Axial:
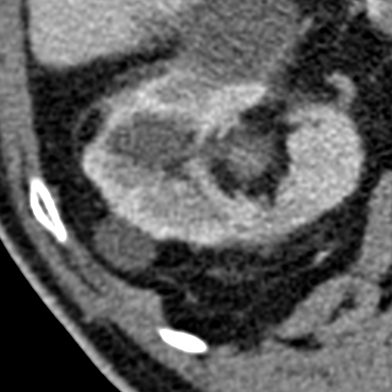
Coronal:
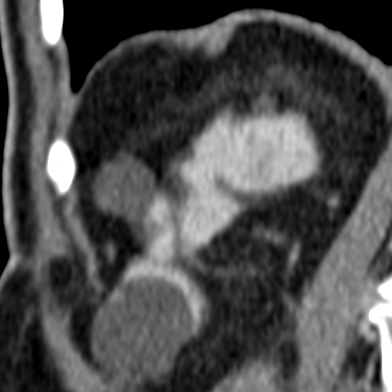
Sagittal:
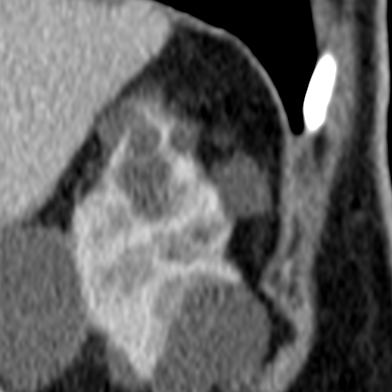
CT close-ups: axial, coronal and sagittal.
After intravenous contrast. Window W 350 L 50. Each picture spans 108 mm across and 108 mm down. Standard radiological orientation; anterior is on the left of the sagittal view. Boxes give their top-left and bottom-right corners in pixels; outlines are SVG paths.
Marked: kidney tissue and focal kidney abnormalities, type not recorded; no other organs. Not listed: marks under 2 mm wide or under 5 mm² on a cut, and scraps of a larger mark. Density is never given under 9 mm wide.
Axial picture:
Right kidney tissue: outline M172 55L185 71L195 72L199 75H214L217 78H266L268 81L264 96L242 109L233 118L217 125H201L196 130V160L199 163V172L211 187H214L229 199H235L238 202L260 209L272 205L286 191L292 179L293 150L299 134V125L302 122V110L306 106H313L342 119L355 135V141L361 154V170L358 173V182L348 199L327 214L313 218L298 230L286 236L271 240H260L257 243H248L245 246H226L223 249H200L197 246H185L182 243H166L150 236L132 221L119 215L93 182V179L84 173V154L87 150V143L96 138L97 128L103 118V113L107 114L112 104L132 84L157 71Z.
[{"finding": "focal lesion", "kidney": "right", "site": "posterolateral part", "size": "19 mm", "density": "attenuation near 5 HU, close to water in density, darker than the nearby kidney tissue (about 120 HU)", "location": "outline M110 215H117L137 225L155 240L156 258L149 267L142 271L117 268L97 249L93 240V230L100 221Z"},
{"finding": "focal lesion", "kidney": "right", "site": "lateral part", "size": "22 mm", "density": "average density 10 HU, near water density, lower than the kidney tissue beside it (about 90 HU)", "location": "outline M135 115H154L160 118L180 138L184 147V158L180 168L173 174H150L147 171H138L115 161L109 155V135L119 125L129 121Z"},
{"finding": "focal lesion", "kidney": "right", "notes": "cut off by the picture's edge", "location": "outline M197 0H291L296 9V17L299 20V32L280 68L269 78H216L213 75H198L194 72L184 71L174 57V27L184 10Z"}]
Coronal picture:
Right kidney tissue: outline M280 113L295 115L313 142L314 165L312 174L302 183L282 185L252 195L239 209L238 214L218 231L207 248L198 249L192 253L185 268L190 273L196 288L203 315L200 322L194 320L195 317L188 300L175 283L154 276L123 280L126 269L149 246L152 225L150 207L152 202L156 196L174 186L181 167L179 159L194 155L186 149L187 143L211 124L231 126L249 119L269 118Z.
[{"finding": "focal lesion", "kidney": "right", "size": "33 mm", "location": "outline M145 276H160L177 283L188 298L195 319L178 354L177 361L163 378L151 380L142 385L113 384L104 377L108 366L99 362L93 352L92 330L94 318L100 309L104 308L118 295L120 283Z"},
{"finding": "focal lesion", "kidney": "right", "site": "lateral part", "size": "20 mm", "location": "outline M121 152H132L138 157L148 168L155 181L154 197L143 221H134L127 217L106 216L102 212L94 193V181L100 171V165Z"},
{"finding": "focal lesion", "kidney": "right", "location": "x1=226 y1=111 x2=261 y2=126"},
{"finding": "focal lesion", "kidney": "right", "location": "x1=252 y1=95 x2=278 y2=110"}]
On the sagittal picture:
Right kidney tissue: in two parts, outline M123 136L127 137V144L115 181L129 197L140 218L146 222H155L161 219L164 183L171 167V154L179 151H191L198 155L199 162L221 200L224 209L222 219L231 231V237L224 248L242 279L230 281L206 276L197 280L193 288L183 296L175 312L169 317L166 345L156 365L155 373L148 378L134 377L122 359L104 356L103 344L90 334L82 280L72 252L66 242L76 224L79 203L99 186V181L103 176L105 143L110 140H118Z and x1=110 y1=89 x2=180 y2=127.
[{"finding": "focal lesion", "kidney": "right", "notes": "cut off by the picture's edge", "location": "outline M20 227L59 233L68 243L82 278L90 324L89 339L76 359L56 380L34 391H8L0 381V233L10 232Z"},
{"finding": "focal lesion", "kidney": "right", "size": "34 mm", "location": "outline M100 114H123L139 117L186 114L198 124L200 135L195 149L177 152L171 157L172 166L164 186L160 221H141L128 197L115 183L127 139L123 137L117 141L100 140L98 138L101 127L98 117Z"},
{"finding": "focal lesion", "kidney": "right", "notes": "partly outside the picture", "location": "outline M200 276H218L244 282L250 295L265 311L267 325L266 350L261 362L253 372L251 383L247 385H218L209 391H150L147 390L125 389L113 378L109 359L111 357L123 358L128 368L137 377L150 375L155 370V364L166 342L168 316L178 306L183 294L192 287Z"},
{"finding": "focal lesion", "kidney": "right", "size": "7 mm", "location": "outline M206 224H211L216 229V236L210 242L203 243L191 236L196 228L204 226Z"},
{"finding": "focal lesion", "kidney": "right", "site": "posterior part", "size": "20 mm", "location": "outline M235 152H243L265 170L270 204L267 214L264 216L239 217L233 222L224 223L222 221L224 209L220 196L210 182L209 175L214 168Z"}]
The focal lesion at x1=91 y1=213 x2=158 y2=273 (axial), x1=92 y1=150 x2=158 y2=224 (coronal) and x1=207 y1=150 x2=272 y2=225 (sagittal) is one and the same: right kidney, 17 mm wide, 17 mm deep and 20 mm tall on these cuts.